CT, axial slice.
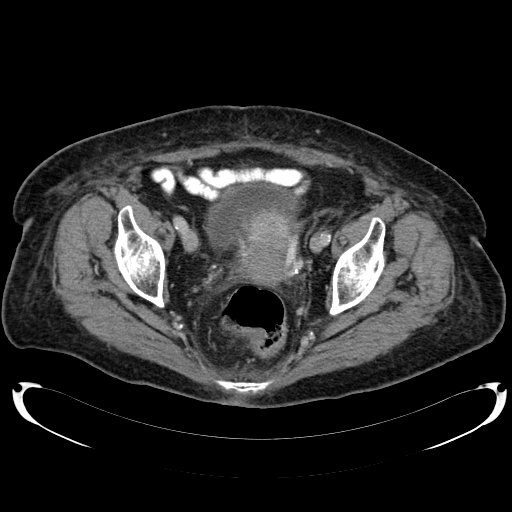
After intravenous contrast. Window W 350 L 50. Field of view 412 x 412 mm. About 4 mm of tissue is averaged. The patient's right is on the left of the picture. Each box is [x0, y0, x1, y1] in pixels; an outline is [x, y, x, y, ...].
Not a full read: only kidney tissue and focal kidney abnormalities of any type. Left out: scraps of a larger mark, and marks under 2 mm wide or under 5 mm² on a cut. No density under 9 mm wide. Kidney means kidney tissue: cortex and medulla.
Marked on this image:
This slice is roughly 12 cm below the level of the kidneys and shows no kidney.